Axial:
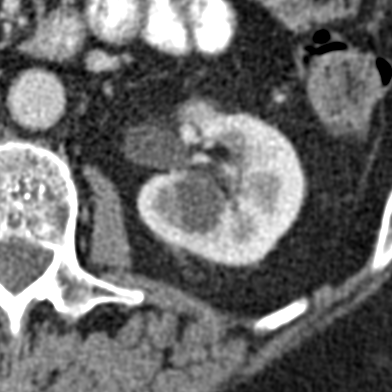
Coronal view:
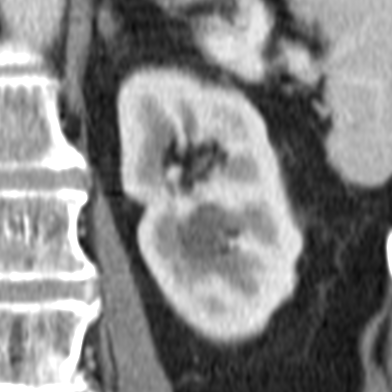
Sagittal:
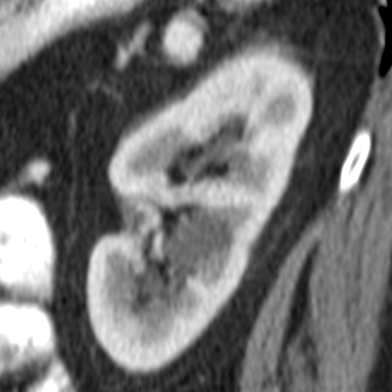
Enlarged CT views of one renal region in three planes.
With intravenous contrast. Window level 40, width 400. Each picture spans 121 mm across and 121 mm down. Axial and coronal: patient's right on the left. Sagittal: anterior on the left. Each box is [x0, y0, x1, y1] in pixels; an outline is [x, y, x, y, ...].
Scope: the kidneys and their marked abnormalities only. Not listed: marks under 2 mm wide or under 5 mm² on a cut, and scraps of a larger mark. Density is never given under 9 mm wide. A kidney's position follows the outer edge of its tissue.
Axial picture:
Left kidney tissue: outline [190, 103, 213, 105, 220, 112, 244, 112, 256, 119, 268, 122, 270, 126, 278, 129, 281, 135, 290, 141, 293, 154, 300, 161, 300, 168, 305, 173, 305, 196, 300, 203, 300, 210, 293, 217, 293, 222, 288, 227, 288, 232, 283, 234, 281, 239, 274, 244, 274, 248, 261, 261, 253, 264, 219, 264, 215, 261, 200, 259, 193, 252, 181, 252, 174, 245, 164, 242, 159, 235, 154, 235, 151, 232, 151, 227, 141, 219, 139, 195, 142, 187, 152, 177, 165, 175, 169, 170, 187, 171, 187, 179, 181, 182, 177, 189, 182, 197, 182, 226, 188, 233, 204, 235, 212, 232, 221, 223, 221, 216, 228, 207, 228, 204, 233, 201, 238, 188, 238, 180, 242, 178, 242, 167, 238, 165, 232, 156, 228, 155, 222, 146, 212, 143, 202, 143, 180, 136, 177, 126, 180, 110], at the level of its interpolar region.
Abnormality of the left kidney, medial part, 20 mm, at [175, 168, 230, 237]; mean about 5 HU, near water density, lower than the kidney tissue beside it (about 130 HU).
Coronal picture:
Left kidney tissue: [113, 64, 307, 345].
The left kidney has an abnormality of 18 mm, interpolar region, at [176, 204, 236, 266].
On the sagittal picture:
Left kidney tissue: outline [262, 46, 274, 47, 282, 54, 292, 57, 304, 68, 312, 89, 309, 122, 298, 144, 286, 188, 276, 208, 271, 213, 254, 242, 249, 262, 245, 267, 239, 284, 200, 336, 167, 365, 154, 372, 129, 372, 117, 365, 106, 355, 105, 350, 96, 340, 93, 333, 91, 317, 86, 303, 86, 274, 91, 260, 91, 253, 96, 242, 106, 235, 114, 235, 123, 230, 131, 230, 141, 235, 141, 271, 138, 286, 139, 302, 142, 307, 145, 307, 151, 299, 170, 297, 182, 281, 186, 269, 196, 264, 203, 264, 215, 255, 225, 254, 232, 247, 234, 237, 228, 229, 231, 224, 228, 221, 220, 220, 202, 208, 194, 211, 192, 202, 188, 196, 183, 200, 145, 201, 140, 204, 141, 209, 135, 211, 128, 210, 118, 194, 113, 190, 110, 182, 110, 167, 113, 156, 127, 134, 138, 124, 143, 123, 149, 115, 156, 113, 167, 104, 173, 103, 181, 95, 190, 93, 193, 87, 216, 66, 251, 48].
22 mm abnormality of the left kidney, interpolar region, at [163, 205, 237, 271].
The abnormality at [175, 168, 230, 237] (axial), [176, 204, 236, 266] (coronal) and [163, 205, 237, 271] (sagittal) is one and the same: left kidney, posteromedial interpolar region, 17 mm wide, 22 mm deep and 19 mm tall on these cuts.